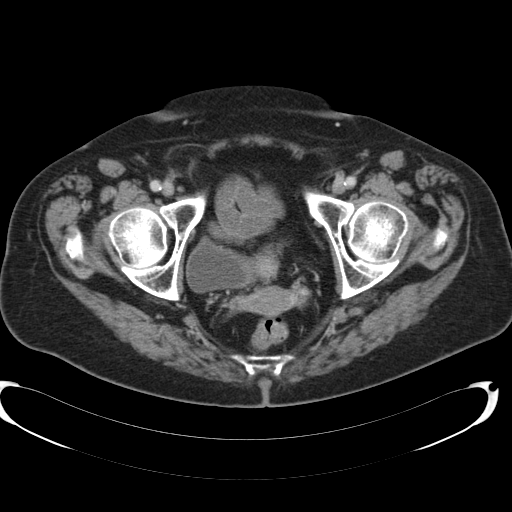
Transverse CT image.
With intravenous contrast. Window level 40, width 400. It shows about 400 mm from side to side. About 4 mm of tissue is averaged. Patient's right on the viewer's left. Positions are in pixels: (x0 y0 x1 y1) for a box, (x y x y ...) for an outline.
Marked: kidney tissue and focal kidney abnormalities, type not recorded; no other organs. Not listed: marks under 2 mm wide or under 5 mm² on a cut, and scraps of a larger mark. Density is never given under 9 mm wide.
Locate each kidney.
No kidney is on this slice, which lies roughly 13 cm below the level of the kidneys.
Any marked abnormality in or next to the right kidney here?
No.
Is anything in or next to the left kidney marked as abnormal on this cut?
No.